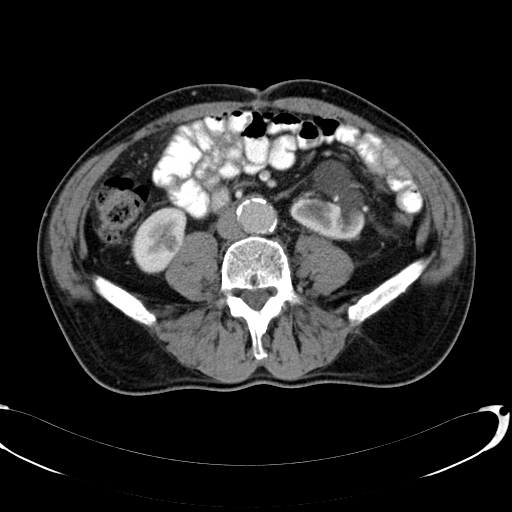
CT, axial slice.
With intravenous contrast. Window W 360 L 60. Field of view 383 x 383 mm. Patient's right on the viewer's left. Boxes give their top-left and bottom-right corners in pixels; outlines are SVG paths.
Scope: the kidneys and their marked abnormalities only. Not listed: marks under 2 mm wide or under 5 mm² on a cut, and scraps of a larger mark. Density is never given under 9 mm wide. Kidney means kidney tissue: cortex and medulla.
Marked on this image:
Right kidney tissue: outline M166 208L178 209L186 215L187 221L186 230L184 231L183 242L179 248L178 253L168 264L166 269L156 274H148L140 269L134 257L135 235L138 232L139 227L143 224V222L146 221L152 214L156 211Z, at the level of its lower third. Left kidney tissue: outline M298 200H317L334 206H338L342 208V212L347 216L351 215L356 210H359L363 213L365 226L362 232L351 240H329L301 225L294 219L291 214V206L295 201Z; the slice crosses its middle third.
The right kidney has an abnormality of 1.1 x 1.0 cm, medial part, at x1=164 y1=235 x2=178 y2=252; average density 60 HU, hypodense to the adjacent parenchyma (115 HU).
No abnormality is recorded in the left kidney on this cut.